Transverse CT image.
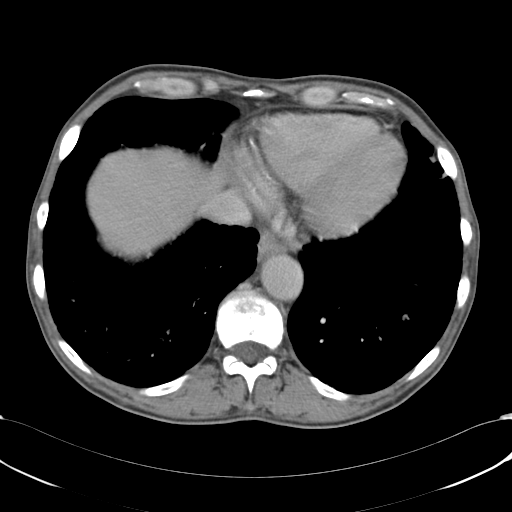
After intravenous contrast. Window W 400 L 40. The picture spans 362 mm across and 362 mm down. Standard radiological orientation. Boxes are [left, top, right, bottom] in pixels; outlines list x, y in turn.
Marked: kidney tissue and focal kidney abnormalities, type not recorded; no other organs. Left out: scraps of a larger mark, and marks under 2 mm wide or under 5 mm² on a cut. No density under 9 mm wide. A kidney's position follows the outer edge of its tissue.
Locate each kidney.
The slice lies above the level of the kidneys, by about 4 cm; no kidney tissue is cut.
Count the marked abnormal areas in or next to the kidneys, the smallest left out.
None.